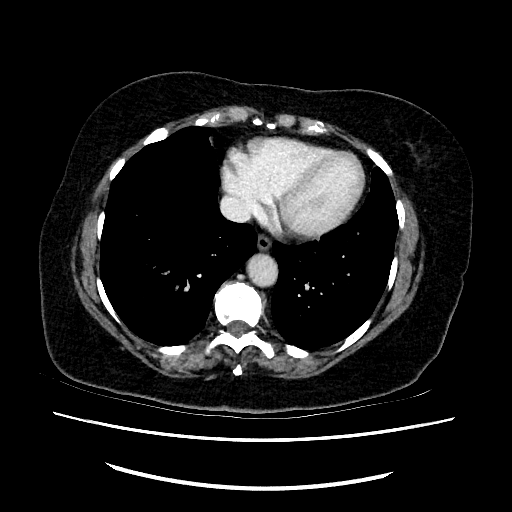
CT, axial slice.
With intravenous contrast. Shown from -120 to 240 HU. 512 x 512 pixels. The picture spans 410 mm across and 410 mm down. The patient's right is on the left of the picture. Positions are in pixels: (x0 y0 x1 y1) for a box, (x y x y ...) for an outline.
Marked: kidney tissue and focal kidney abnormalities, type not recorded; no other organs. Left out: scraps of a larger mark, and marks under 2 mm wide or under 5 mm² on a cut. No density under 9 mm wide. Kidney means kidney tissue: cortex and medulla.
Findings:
The slice lies above the level of the kidneys, by about 6 cm; no kidney tissue is cut.